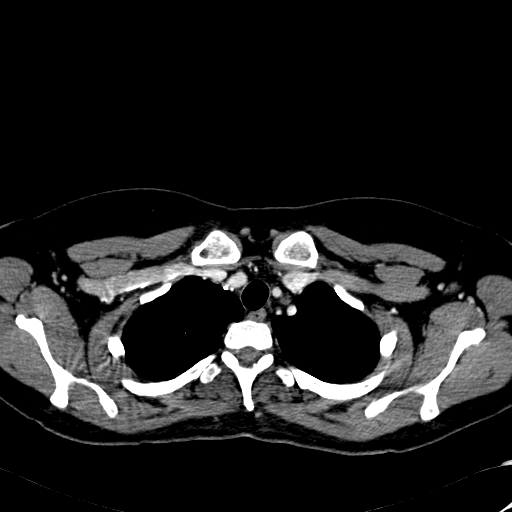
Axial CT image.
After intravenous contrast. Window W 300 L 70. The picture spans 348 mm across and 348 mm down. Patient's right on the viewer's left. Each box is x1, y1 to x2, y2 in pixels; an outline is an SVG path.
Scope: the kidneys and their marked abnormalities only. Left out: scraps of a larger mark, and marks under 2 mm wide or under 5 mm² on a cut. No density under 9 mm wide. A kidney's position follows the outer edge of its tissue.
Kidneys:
The slice lies above the level of the kidneys, by roughly 23 cm; no kidney tissue is cut.